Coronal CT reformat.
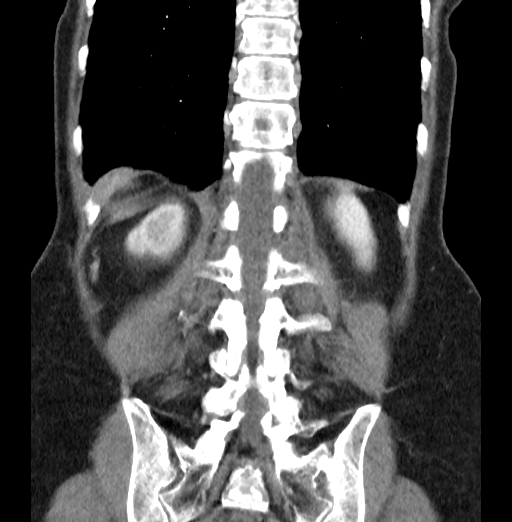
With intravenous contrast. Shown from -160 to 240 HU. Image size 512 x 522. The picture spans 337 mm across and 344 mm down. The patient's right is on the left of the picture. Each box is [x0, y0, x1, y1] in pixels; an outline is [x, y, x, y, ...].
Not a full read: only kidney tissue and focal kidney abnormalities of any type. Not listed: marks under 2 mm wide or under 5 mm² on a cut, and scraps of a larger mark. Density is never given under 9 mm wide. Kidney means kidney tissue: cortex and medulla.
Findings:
Right kidney [125, 202, 188, 262]. Left kidney [328, 186, 377, 269].
No focal abnormality is marked in either kidney on this image.